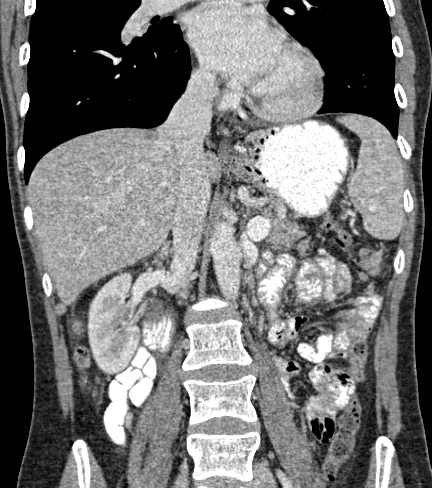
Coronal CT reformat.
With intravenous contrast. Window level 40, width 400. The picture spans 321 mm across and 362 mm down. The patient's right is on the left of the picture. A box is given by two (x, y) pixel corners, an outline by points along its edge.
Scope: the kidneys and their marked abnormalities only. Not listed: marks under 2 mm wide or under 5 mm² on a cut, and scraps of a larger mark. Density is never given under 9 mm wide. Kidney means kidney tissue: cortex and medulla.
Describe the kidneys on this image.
Right kidney tissue: outline (120, 274) (129, 274) (130, 276) (130, 287) (128, 295) (125, 300) (126, 310) (124, 313) (124, 322) (136, 324) (138, 326) (139, 345) (136, 349) (136, 352) (132, 355) (131, 360) (127, 363) (127, 365) (116, 372) (110, 373) (99, 367) (94, 357) (89, 333) (90, 308) (94, 298) (98, 292) (104, 287) (105, 284). The left kidney is not seen on this cut.
No lesion is recorded in the right kidney on this cut.